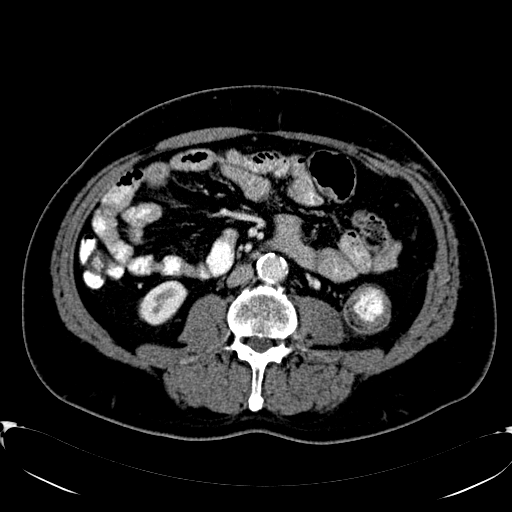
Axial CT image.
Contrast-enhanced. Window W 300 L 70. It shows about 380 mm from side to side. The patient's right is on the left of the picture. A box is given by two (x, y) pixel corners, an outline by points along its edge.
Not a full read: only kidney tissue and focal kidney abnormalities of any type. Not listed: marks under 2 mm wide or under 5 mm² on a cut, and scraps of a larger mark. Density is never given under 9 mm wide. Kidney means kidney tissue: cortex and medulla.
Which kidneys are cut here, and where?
Right kidney tissue: (139, 280)-(187, 325); the slice crosses its lower pole. The left kidney is not seen on this cut.
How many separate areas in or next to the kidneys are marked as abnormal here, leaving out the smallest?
None.
The right kidney shows no marked lesion here.